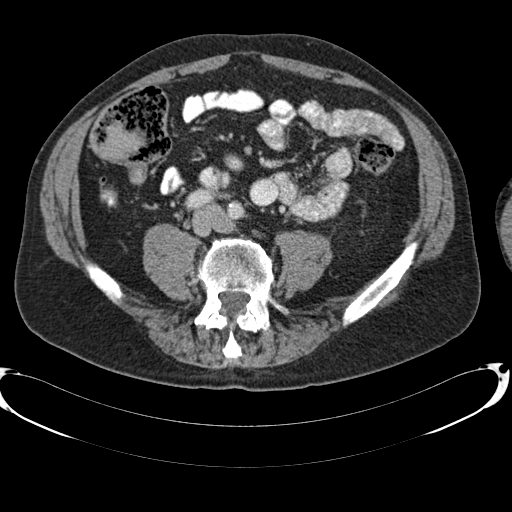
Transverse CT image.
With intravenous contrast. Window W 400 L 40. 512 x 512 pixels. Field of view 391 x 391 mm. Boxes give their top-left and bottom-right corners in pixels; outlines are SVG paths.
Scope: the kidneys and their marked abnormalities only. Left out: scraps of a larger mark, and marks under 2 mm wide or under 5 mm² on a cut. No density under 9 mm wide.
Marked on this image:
The slice lies below the level of the kidneys, by less than 3 cm; no kidney tissue is cut.